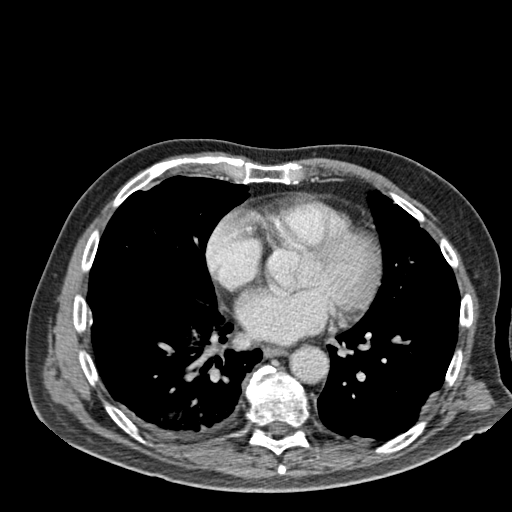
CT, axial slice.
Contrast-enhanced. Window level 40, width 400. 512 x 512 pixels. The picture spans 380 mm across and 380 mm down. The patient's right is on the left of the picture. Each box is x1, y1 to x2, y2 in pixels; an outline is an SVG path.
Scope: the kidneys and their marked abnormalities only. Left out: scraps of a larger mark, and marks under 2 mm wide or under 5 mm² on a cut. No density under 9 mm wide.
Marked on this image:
No kidney is on this slice, which lies roughly 11 cm above the level of the kidney.